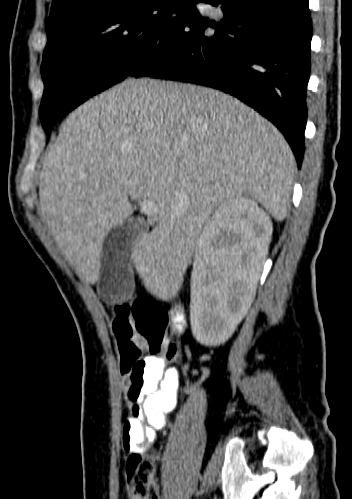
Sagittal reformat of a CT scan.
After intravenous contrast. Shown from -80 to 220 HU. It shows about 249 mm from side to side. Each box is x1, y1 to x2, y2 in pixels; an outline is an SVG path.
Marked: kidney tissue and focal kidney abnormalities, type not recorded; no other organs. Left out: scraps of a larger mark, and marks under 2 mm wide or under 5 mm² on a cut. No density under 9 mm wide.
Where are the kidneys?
Right kidney x1=187 y1=197 x2=275 y2=350.
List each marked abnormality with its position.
No focal abnormality is marked in the right kidney on this image.